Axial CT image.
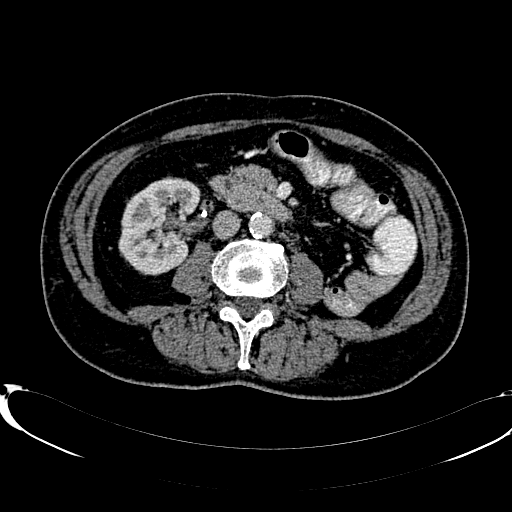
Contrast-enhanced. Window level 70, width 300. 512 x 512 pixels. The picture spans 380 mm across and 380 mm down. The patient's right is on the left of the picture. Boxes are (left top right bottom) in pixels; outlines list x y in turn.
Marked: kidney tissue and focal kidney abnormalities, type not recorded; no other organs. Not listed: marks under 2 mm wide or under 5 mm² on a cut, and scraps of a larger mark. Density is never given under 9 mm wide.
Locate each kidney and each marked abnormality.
The right renal parenchyma is at (117 176 202 278), cut through its mid portion. The left kidney is absent.